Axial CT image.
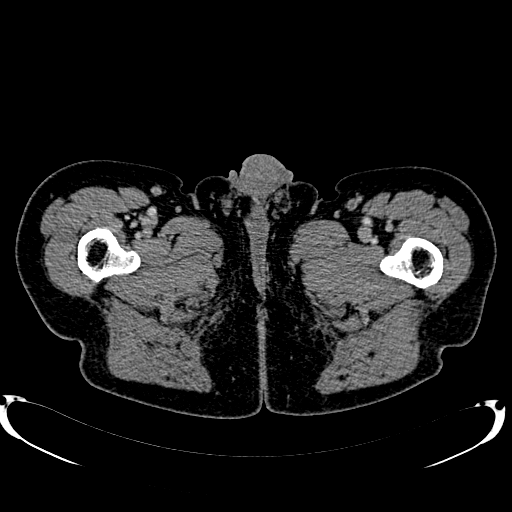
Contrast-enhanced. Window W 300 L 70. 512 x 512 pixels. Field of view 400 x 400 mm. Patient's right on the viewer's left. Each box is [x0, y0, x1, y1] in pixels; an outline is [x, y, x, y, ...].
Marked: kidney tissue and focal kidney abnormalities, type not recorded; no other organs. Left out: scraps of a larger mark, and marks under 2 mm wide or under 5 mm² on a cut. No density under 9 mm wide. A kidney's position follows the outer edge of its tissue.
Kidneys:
The slice lies below the level of the kidneys, by about 24 cm; no kidney tissue is cut.